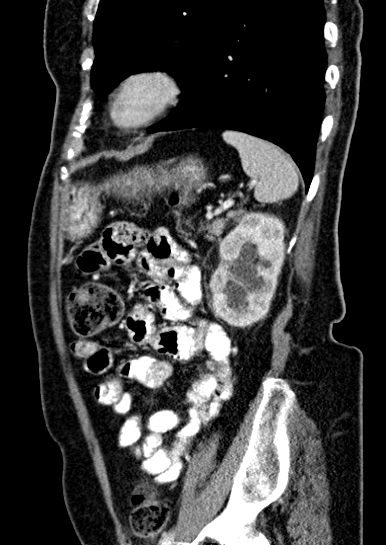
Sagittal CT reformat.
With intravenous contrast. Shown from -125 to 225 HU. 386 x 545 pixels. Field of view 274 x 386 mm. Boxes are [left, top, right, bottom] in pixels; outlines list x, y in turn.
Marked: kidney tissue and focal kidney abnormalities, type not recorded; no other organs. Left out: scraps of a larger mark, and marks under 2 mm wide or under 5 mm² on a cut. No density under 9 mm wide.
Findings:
Left kidney [208, 211, 287, 330].
The left kidney shows no marked focal lesion here.